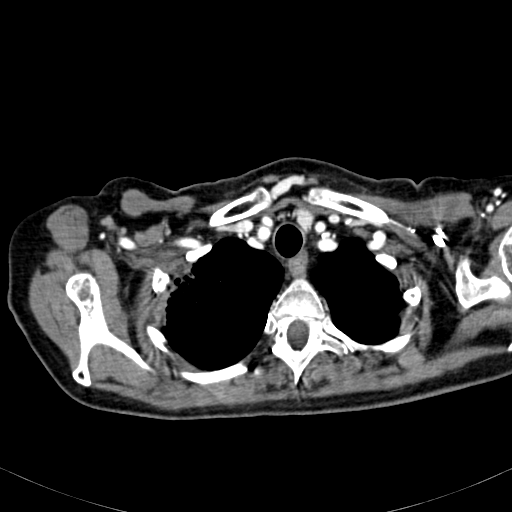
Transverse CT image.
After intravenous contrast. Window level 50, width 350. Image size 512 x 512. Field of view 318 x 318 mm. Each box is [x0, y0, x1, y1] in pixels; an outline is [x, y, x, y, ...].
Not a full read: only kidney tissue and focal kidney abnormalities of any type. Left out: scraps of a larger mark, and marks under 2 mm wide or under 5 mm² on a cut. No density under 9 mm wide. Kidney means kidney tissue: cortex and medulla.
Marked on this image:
This slice is roughly 23 cm above the level of the kidneys and shows no kidney.